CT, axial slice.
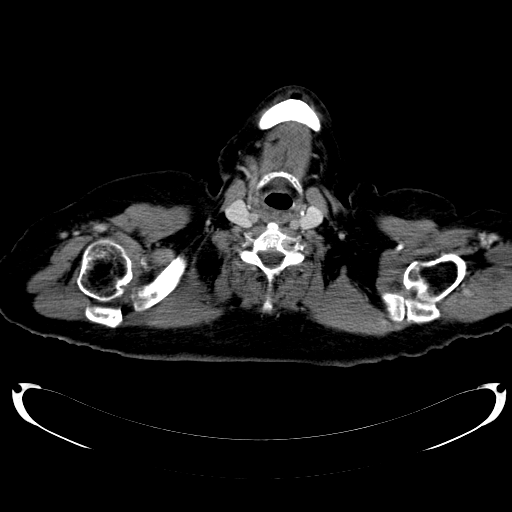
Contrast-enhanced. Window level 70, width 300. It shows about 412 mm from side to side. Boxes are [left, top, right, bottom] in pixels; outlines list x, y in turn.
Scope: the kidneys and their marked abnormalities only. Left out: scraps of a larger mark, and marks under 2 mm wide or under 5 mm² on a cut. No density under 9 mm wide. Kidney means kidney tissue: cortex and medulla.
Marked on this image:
No kidney is on this slice, which lies roughly 27 cm above the level of the kidneys.